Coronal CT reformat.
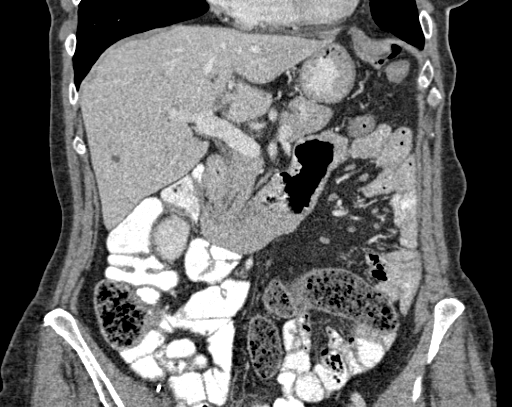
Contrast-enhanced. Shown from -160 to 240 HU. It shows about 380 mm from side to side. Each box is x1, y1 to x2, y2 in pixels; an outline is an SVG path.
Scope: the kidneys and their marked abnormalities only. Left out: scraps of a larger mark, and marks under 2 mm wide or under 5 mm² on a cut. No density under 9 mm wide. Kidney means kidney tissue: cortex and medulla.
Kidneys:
Right kidney x1=153 y1=214 x2=191 y2=263. No left kidney on this image.
The right kidney shows no marked abnormality here.